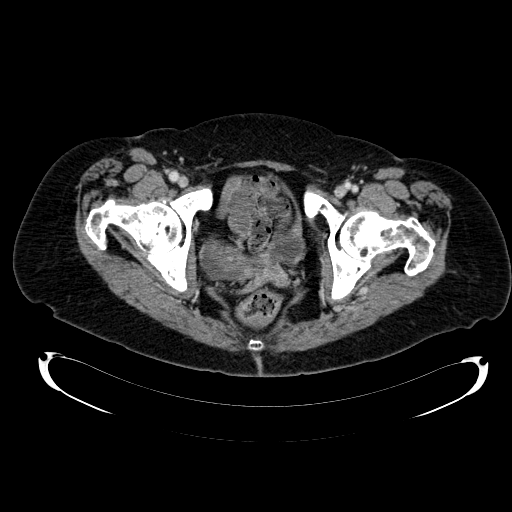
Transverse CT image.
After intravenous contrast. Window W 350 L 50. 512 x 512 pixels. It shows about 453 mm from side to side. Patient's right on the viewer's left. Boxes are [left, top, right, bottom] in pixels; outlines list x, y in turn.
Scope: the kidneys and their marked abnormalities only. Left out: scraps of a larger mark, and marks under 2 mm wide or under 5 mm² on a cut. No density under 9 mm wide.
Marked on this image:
The slice lies below the level of the kidneys, by about 16 cm; no kidney tissue is cut.